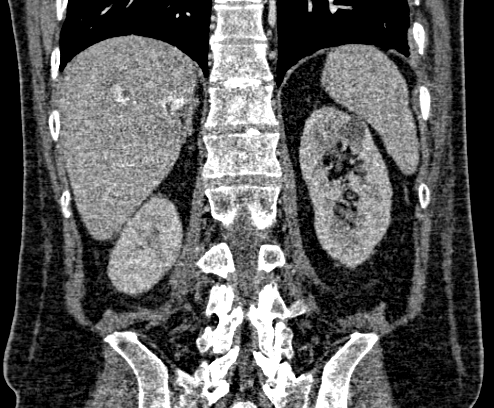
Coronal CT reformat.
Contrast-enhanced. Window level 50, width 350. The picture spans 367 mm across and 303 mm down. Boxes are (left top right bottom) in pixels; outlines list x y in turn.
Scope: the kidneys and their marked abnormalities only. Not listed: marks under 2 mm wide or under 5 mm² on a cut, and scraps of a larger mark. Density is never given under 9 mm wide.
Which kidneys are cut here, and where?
Right kidney tissue: (105 194 184 295). Left kidney tissue: outline (320 108 335 108 345 113 348 113 351 116 347 123 343 124 340 127 338 132 339 134 348 139 350 143 359 143 364 136 366 126 370 129 373 144 378 150 387 167 387 172 392 189 391 214 388 229 386 231 386 235 376 246 371 257 358 266 346 266 336 261 329 255 321 243 315 227 315 209 312 200 309 196 306 181 301 171 300 146 302 143 303 130 312 113).
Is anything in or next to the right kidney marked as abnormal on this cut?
No. No focal abnormality is recorded in the right kidney on this cut.
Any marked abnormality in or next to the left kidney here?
Yes. The left kidney has a focal abnormality of 20 mm, lateral upper third, at (337 116 366 144); average density 10 HU, hypodense to the adjacent parenchyma (70 HU).